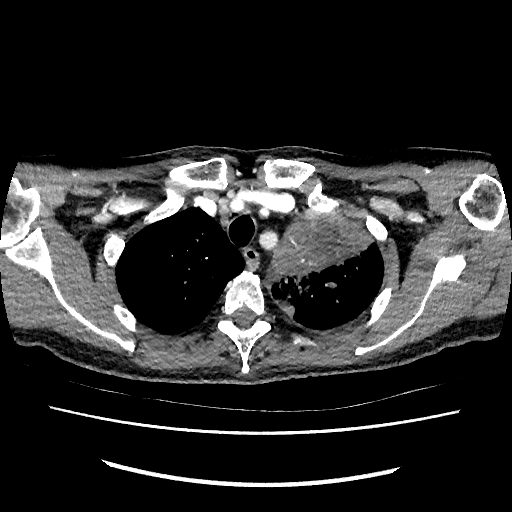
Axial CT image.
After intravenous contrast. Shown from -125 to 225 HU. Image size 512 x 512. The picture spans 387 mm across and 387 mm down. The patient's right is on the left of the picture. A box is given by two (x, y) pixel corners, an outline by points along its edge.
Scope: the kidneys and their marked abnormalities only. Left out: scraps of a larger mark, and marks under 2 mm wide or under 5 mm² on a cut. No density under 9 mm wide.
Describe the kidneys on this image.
This slice is roughly 24 cm above the level of the kidney and shows no kidney.